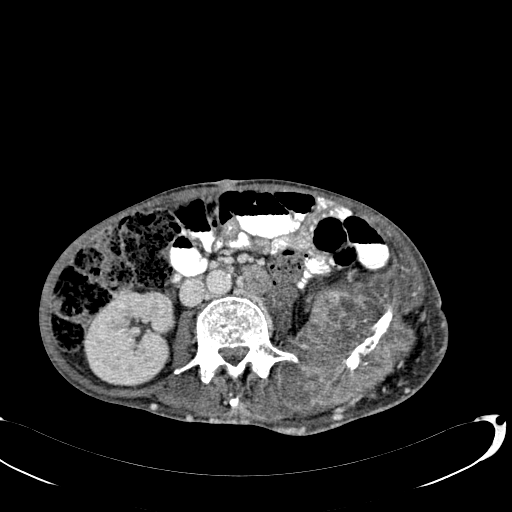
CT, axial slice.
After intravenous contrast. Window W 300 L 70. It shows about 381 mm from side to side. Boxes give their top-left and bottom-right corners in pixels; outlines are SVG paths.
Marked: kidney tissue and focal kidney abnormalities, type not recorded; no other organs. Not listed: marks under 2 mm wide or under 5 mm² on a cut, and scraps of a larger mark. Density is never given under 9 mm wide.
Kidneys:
Right kidney x1=84 y1=291 x2=175 y2=387. The left renal fossa holds no kidney.
The right kidney shows no marked lesion here.